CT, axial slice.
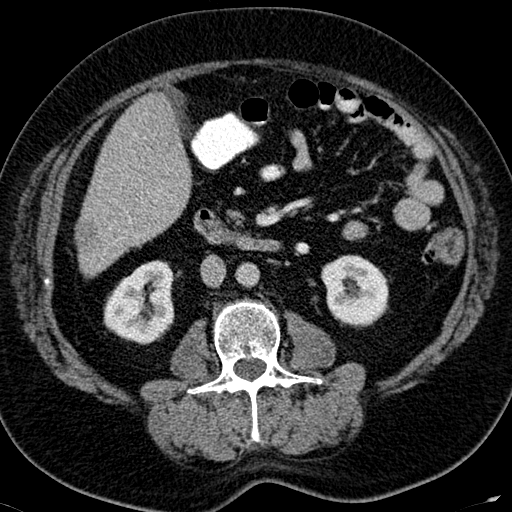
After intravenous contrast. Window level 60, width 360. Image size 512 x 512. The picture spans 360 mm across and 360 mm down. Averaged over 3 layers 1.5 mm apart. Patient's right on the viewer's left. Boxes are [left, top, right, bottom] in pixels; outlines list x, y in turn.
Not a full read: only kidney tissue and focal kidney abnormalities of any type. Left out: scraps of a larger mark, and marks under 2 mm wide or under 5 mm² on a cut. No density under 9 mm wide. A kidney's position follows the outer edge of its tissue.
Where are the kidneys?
Right kidney tissue: outline [156, 260, 159, 262, 166, 263, 173, 273, 171, 298, 174, 306, 174, 317, 172, 318, 171, 324, 169, 325, 168, 329, 156, 340, 152, 341, 151, 343, 138, 343, 137, 341, 128, 340, 127, 338, 119, 336, 117, 333, 115, 333, 107, 326, 107, 324, 105, 323, 105, 306, 107, 305, 108, 299, 110, 298, 112, 292, 117, 288, 118, 284, 125, 277, 130, 276, 138, 267, 145, 265, 146, 263, 155, 262]. Left kidney tissue: outline [349, 255, 360, 256, 363, 257, 365, 260, 368, 260, 372, 265, 377, 267, 383, 273, 385, 281, 387, 282, 387, 307, 385, 308, 384, 313, 377, 320, 375, 320, 371, 324, 367, 324, 366, 326, 356, 326, 355, 324, 348, 324, 338, 320, 334, 316, 333, 312, 330, 310, 329, 304, 327, 303, 327, 288, 323, 280, 324, 267, 329, 263, 333, 262, 334, 260, 336, 260, 338, 257].
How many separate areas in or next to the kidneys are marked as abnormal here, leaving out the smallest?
None to list on this cut.